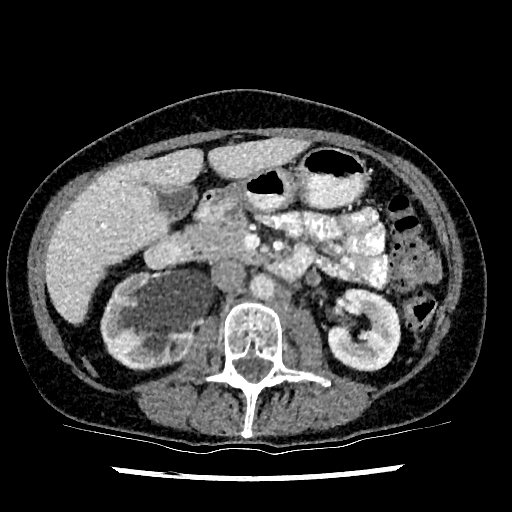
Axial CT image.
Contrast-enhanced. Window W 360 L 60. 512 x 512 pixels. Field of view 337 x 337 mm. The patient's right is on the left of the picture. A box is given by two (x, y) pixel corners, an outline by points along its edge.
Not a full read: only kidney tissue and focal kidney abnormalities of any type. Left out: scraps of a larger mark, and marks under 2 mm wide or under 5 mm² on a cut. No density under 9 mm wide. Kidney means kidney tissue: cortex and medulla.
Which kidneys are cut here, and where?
The right renal parenchyma is at (100, 271)-(195, 371); the slice crosses its interpolar region. The left renal parenchyma is at (328, 288)-(403, 373), cut through its interpolar region.
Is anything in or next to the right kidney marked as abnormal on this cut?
No. No focal abnormality is recorded in the right kidney on this cut.
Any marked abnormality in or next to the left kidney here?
No. The left kidney shows no marked focal abnormality here.